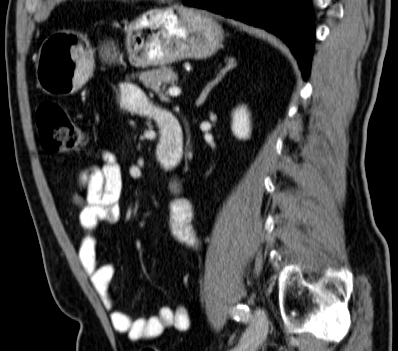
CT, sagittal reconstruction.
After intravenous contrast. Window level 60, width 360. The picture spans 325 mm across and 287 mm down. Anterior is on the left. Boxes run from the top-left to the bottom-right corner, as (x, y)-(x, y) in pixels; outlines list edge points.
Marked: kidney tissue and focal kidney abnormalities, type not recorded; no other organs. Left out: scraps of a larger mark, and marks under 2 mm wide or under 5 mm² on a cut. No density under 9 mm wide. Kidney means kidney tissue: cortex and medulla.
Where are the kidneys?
Left kidney (230, 104)-(252, 140).
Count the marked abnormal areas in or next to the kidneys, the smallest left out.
None.
No focal abnormality is marked in the left kidney on this image.